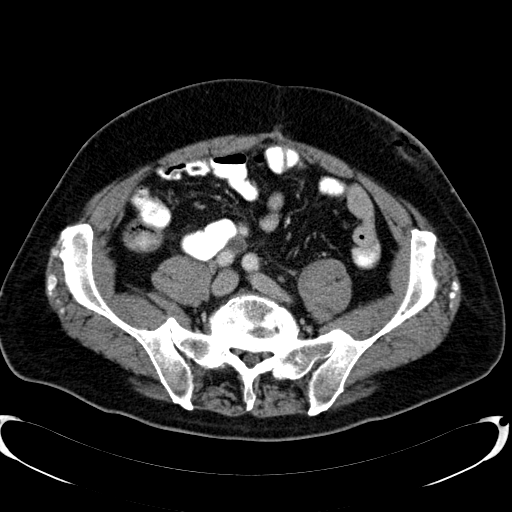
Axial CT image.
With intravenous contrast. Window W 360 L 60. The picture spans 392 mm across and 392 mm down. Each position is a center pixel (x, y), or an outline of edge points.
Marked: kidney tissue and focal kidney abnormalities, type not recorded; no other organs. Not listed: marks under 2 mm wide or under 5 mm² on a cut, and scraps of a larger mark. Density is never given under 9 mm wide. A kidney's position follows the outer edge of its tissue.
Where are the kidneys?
The slice lies below the level of the kidneys, by roughly 5 cm; no kidney tissue is cut.
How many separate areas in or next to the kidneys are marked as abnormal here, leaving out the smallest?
None.